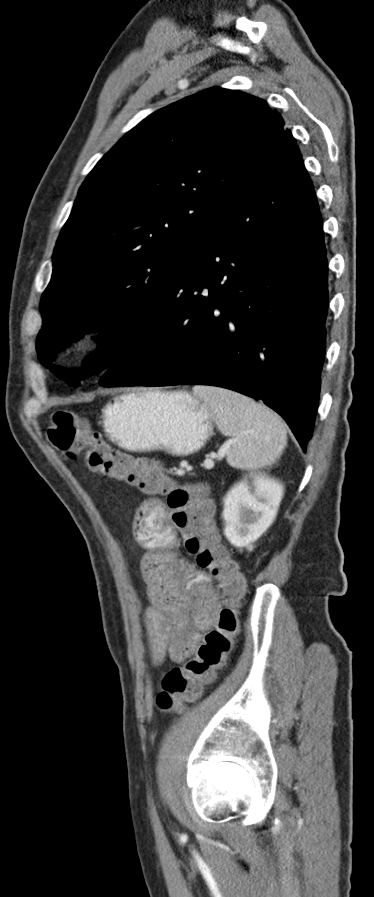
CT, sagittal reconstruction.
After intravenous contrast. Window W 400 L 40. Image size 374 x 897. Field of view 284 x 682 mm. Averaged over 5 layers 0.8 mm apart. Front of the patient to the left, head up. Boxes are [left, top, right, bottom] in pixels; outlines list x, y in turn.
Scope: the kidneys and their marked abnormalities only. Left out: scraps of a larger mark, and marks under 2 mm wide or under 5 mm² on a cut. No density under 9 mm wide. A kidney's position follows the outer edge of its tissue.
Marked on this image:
Left kidney tissue: outline [254, 476, 267, 476, 277, 481, 282, 485, 284, 494, 273, 523, 264, 535, 260, 538, 255, 547, 251, 550, 240, 550, 227, 539, 224, 532, 224, 498, 237, 483].